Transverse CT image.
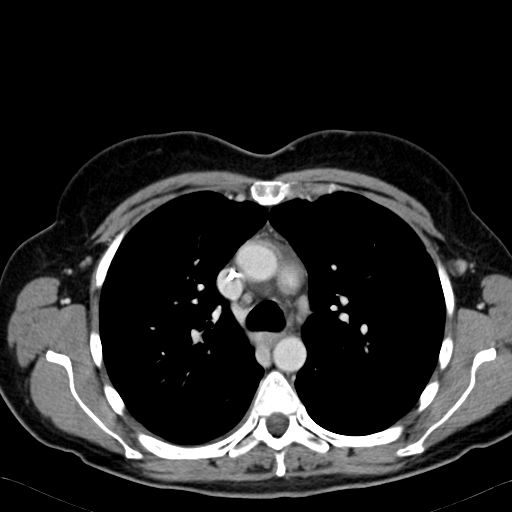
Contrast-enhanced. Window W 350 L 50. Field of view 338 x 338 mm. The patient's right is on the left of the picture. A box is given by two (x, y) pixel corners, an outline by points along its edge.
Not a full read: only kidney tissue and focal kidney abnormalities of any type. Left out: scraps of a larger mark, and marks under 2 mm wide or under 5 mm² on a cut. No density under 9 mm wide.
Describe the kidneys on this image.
The slice lies above the level of the kidneys, by roughly 15 cm; no kidney tissue is cut.